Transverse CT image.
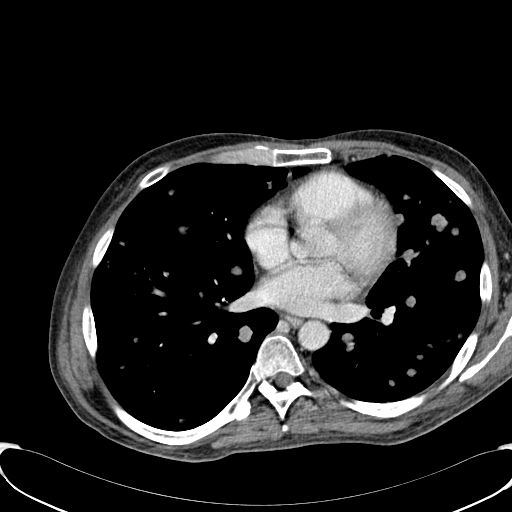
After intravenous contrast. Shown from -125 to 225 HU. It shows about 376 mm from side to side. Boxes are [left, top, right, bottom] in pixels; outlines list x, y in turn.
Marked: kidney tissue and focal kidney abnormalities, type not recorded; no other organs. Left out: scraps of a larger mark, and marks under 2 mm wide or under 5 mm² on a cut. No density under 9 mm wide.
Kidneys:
The slice lies above the level of the kidneys, by about 12 cm; no kidney tissue is cut.